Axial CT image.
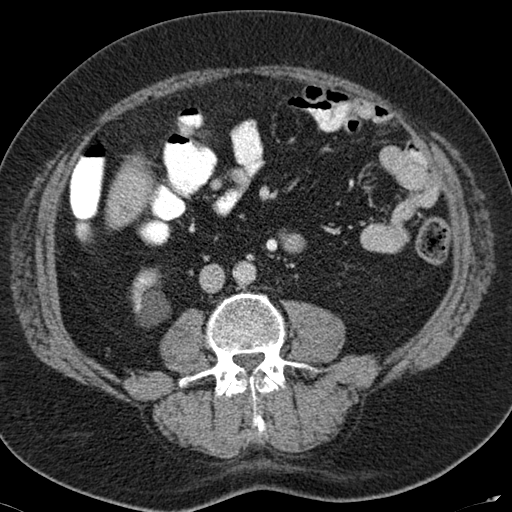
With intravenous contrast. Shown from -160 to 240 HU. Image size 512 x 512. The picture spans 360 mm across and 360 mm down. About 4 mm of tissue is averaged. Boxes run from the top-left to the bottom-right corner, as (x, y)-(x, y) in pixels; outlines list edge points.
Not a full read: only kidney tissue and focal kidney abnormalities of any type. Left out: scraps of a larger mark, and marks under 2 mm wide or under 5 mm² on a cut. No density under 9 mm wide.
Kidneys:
Right kidney tissue: outline (145, 270) (155, 270) (156, 272) (158, 272) (159, 287) (160, 288) (159, 290) (155, 289) (148, 290) (141, 296) (141, 302) (140, 303) (141, 308) (136, 314) (134, 313) (134, 301) (133, 300) (134, 288) (135, 287) (134, 285) (139, 276) (139, 274) (144, 272); the slice crosses its lower pole. This cut lies at the very end of the left kidney.
| Finding and side | Description | Size on this cut | Attenuation | Position |
|---|---|---|---|---|
| focal lesion, right kidney | posterior part | 29 mm | average density 5 HU, near water density | (135, 288)-(173, 328) |